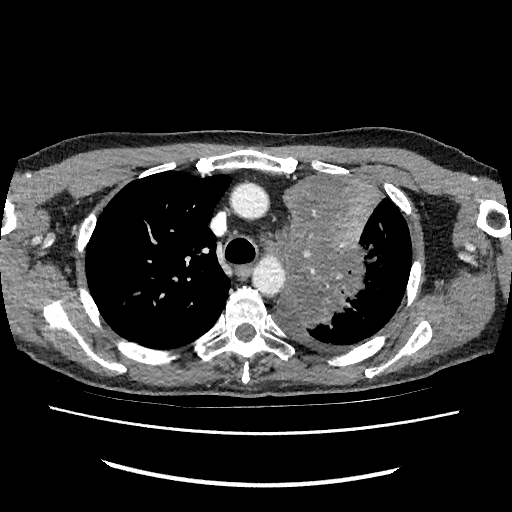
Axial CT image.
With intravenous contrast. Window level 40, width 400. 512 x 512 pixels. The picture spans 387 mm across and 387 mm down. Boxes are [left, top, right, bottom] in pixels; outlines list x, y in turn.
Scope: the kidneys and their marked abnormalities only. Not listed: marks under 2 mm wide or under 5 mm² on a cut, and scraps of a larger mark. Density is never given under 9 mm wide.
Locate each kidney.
This slice is about 20 cm above the level of the kidney and shows no kidney.
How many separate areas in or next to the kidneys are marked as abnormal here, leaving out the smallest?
None.